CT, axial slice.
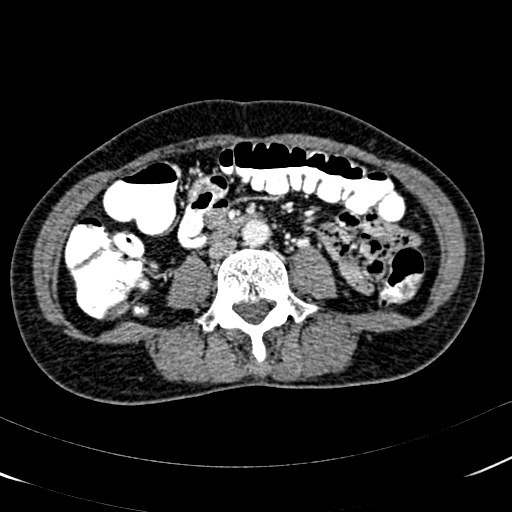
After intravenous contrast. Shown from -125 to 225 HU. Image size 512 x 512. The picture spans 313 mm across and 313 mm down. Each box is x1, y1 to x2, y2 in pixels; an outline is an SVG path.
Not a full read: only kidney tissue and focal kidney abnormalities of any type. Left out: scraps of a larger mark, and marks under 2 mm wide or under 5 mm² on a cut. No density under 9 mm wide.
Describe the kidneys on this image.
This slice is less than 3 cm below the level of the kidneys and shows no kidney.